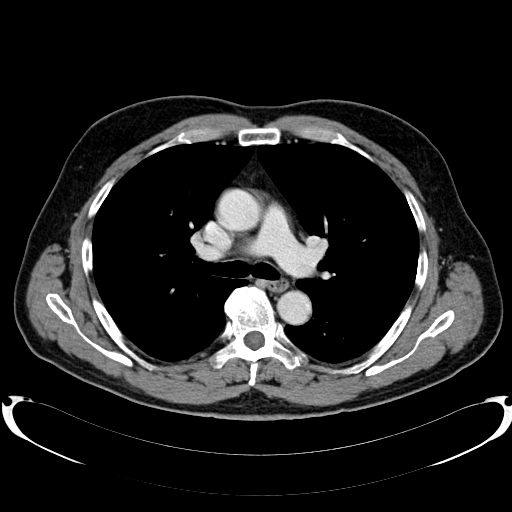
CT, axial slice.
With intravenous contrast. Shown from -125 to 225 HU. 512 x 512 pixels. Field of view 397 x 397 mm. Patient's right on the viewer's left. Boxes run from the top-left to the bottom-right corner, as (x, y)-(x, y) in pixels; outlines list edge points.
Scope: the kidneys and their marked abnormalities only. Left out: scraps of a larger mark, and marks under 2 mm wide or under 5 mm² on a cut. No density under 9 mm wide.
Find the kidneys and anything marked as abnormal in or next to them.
This slice is about 18 cm above the level of the kidneys and shows no kidney.